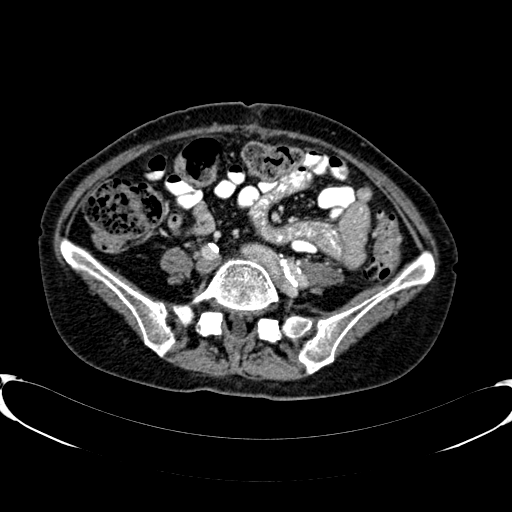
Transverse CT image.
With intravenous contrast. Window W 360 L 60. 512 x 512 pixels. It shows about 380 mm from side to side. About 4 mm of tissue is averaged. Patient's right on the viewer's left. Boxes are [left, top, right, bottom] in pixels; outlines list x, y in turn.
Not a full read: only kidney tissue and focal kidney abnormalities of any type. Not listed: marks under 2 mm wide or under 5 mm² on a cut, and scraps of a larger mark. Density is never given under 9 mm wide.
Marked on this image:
The slice lies below the level of the kidney, by less than 3 cm; no kidney tissue is cut.